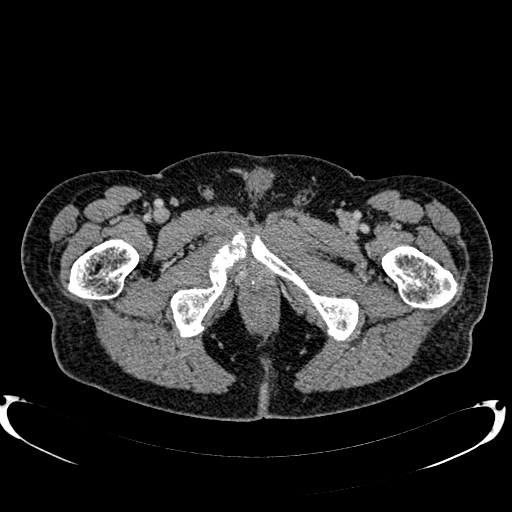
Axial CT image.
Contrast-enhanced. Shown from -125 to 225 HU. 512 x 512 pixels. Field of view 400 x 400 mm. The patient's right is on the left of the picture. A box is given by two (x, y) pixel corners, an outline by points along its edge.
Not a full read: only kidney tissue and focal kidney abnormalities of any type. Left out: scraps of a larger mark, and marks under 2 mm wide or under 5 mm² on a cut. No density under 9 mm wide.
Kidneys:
The slice lies below the level of the kidneys, by roughly 21 cm; no kidney tissue is cut.